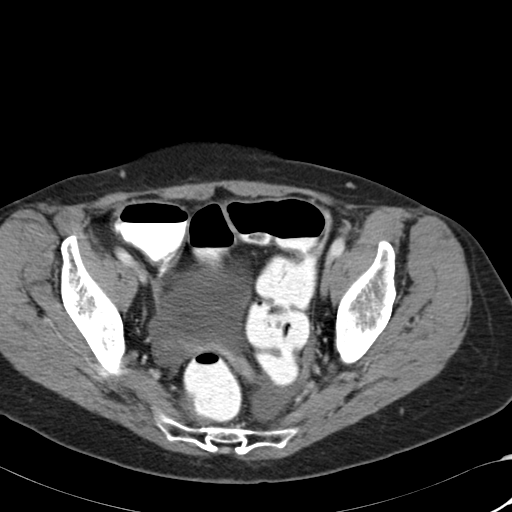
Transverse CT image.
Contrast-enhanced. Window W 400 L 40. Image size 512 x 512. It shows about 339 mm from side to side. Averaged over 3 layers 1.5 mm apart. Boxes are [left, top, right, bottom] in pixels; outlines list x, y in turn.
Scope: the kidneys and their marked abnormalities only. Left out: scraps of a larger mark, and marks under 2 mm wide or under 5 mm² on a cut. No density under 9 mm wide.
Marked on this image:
No kidney is on this slice, which lies about 12 cm below the level of the kidney.